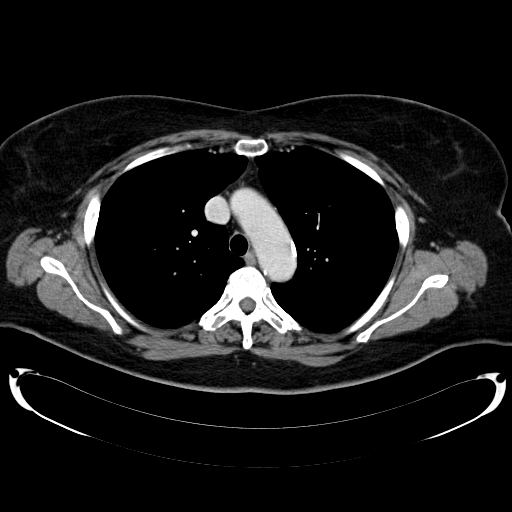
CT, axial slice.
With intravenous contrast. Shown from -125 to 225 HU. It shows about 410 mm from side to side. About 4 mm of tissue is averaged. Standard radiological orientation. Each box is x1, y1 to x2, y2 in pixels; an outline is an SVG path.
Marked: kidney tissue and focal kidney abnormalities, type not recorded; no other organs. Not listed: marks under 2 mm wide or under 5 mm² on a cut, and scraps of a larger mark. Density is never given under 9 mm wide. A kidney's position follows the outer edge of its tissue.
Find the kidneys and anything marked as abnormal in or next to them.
The slice lies above the level of the kidney, by roughly 25 cm; no kidney tissue is cut.